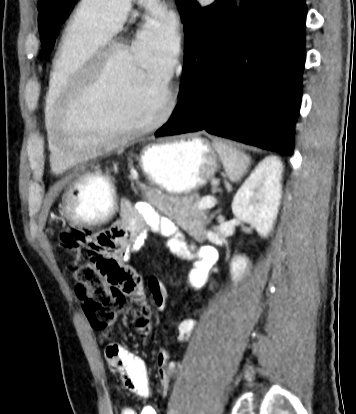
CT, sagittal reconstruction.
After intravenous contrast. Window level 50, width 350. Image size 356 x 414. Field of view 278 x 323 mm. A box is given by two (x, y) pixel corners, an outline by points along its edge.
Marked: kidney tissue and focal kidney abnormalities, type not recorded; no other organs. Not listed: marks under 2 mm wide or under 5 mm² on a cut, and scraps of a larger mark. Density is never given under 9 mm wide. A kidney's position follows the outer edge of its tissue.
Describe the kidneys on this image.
Left kidney tissue: in two parts, outline (271, 155) (280, 159) (282, 167) (281, 194) (279, 197) (274, 225) (266, 234) (262, 235) (252, 225) (236, 217) (231, 210) (231, 205) (239, 189) (250, 175) (256, 170) (261, 162) and outline (235, 257) (246, 257) (249, 259) (247, 270) (238, 280) (234, 280) (231, 275) (231, 263) (232, 260).
The left kidney shows no marked focal abnormality here.